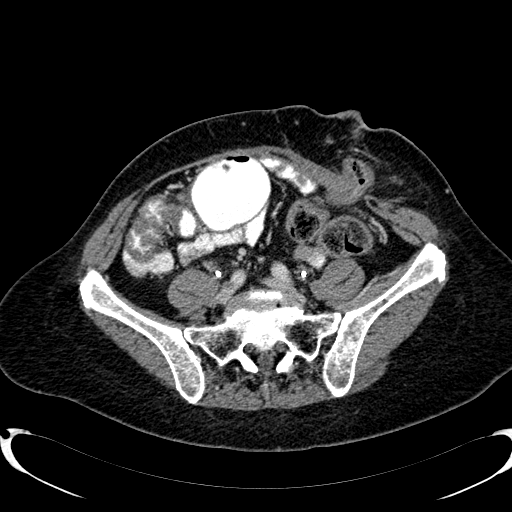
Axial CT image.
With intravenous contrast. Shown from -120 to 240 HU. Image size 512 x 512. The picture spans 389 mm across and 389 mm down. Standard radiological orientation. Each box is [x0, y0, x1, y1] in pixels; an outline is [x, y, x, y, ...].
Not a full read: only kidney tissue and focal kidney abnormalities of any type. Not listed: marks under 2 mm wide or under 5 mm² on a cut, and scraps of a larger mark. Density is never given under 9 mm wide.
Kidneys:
The slice lies below the level of the kidneys, by roughly 7 cm; no kidney tissue is cut.